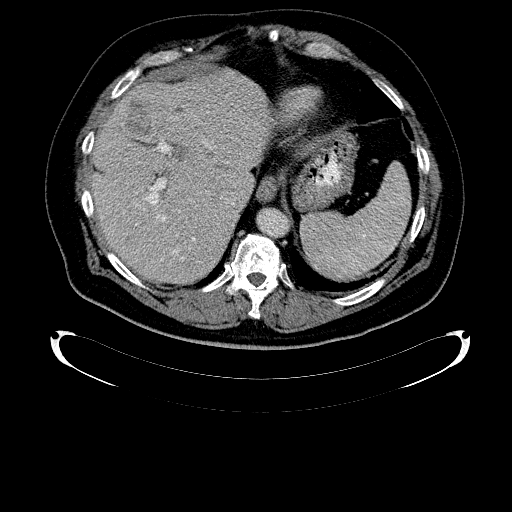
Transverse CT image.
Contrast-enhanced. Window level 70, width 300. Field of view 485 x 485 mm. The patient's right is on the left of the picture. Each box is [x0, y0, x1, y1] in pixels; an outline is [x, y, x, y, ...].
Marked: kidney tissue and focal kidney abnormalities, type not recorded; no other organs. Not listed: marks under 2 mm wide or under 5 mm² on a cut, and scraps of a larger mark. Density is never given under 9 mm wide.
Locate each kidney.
The slice lies above the level of the kidneys, by about 4 cm; no kidney tissue is cut.
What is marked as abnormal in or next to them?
None.